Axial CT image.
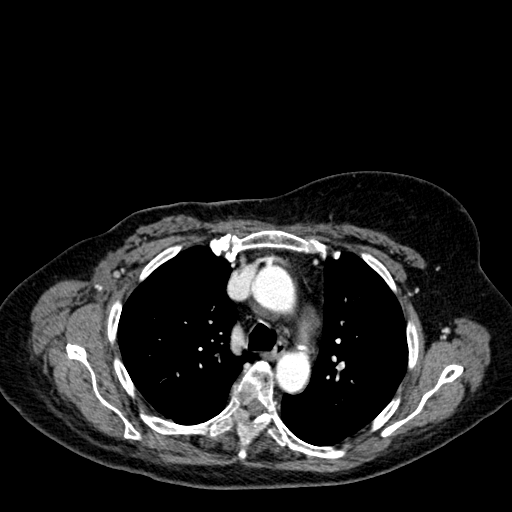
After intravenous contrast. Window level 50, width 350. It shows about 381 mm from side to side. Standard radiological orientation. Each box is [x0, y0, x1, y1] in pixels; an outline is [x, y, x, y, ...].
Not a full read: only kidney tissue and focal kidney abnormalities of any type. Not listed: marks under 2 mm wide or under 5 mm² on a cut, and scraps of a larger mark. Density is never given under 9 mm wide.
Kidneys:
The slice lies above the level of the kidneys, by roughly 15 cm; no kidney tissue is cut.